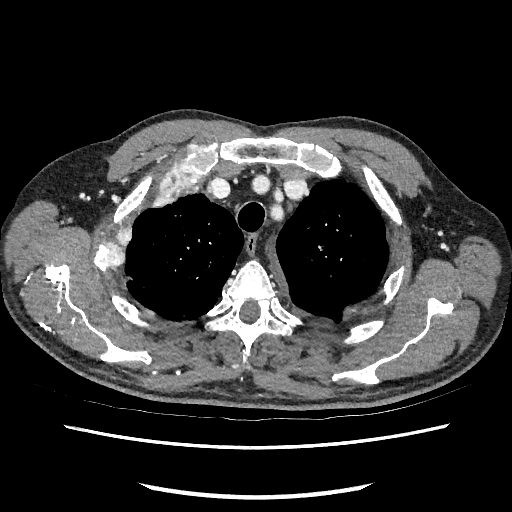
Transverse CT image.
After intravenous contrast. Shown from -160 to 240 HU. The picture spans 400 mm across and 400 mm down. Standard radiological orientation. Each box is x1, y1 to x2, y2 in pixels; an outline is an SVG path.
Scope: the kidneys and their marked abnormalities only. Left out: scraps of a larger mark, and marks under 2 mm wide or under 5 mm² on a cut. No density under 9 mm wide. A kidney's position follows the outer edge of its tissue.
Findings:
This slice is roughly 20 cm above the level of the kidneys and shows no kidney.